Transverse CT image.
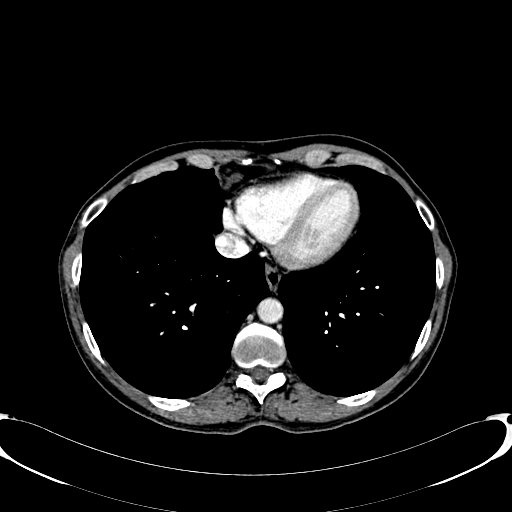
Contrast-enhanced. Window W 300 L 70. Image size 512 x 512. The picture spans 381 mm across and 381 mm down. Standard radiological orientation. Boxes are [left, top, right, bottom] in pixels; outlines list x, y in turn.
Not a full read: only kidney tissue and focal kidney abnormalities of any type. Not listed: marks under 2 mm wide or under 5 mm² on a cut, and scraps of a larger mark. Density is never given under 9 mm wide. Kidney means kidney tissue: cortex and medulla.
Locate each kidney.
The slice lies above the level of the kidneys, by about 6 cm; no kidney tissue is cut.
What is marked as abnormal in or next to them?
None.